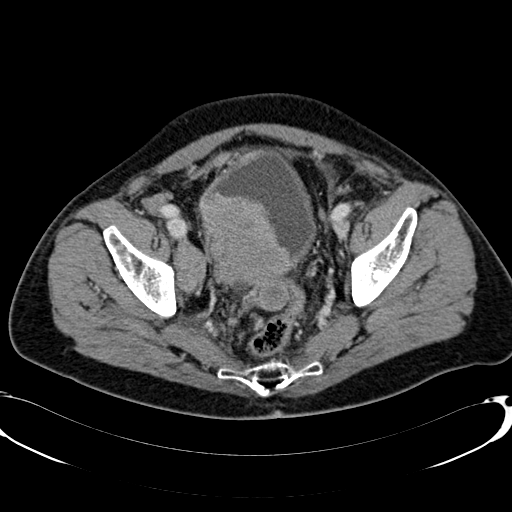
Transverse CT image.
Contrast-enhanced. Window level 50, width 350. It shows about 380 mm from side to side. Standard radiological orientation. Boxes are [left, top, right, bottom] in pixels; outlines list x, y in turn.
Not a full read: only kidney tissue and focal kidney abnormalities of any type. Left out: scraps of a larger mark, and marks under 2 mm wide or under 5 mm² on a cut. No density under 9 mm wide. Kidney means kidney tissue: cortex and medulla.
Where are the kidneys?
The slice lies below the level of the kidneys, by about 13 cm; no kidney tissue is cut.
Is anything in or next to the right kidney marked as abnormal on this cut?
No.
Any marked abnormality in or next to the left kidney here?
No.